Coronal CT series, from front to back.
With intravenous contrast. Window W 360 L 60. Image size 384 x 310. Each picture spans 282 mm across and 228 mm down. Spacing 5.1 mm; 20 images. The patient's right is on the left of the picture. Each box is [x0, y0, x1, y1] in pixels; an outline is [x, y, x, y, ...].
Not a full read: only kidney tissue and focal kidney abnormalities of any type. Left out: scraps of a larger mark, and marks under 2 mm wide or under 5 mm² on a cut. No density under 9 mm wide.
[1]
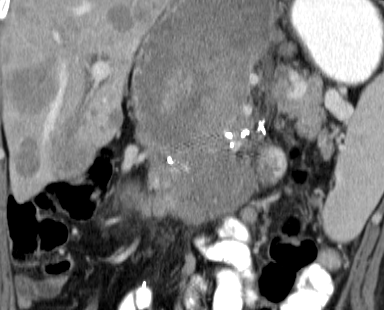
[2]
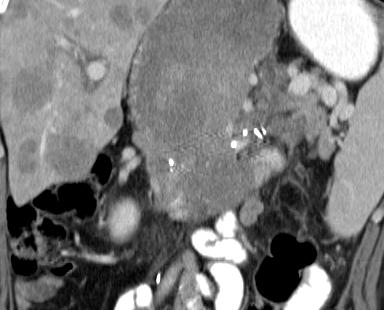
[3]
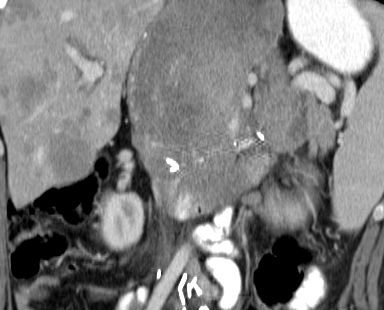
The right kidney comes into view on image 2. Left kidney: first seen on image 3. No focal abnormality is marked on images 1 to 3.
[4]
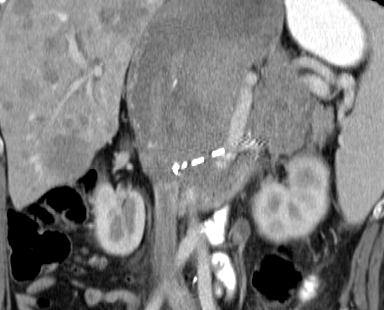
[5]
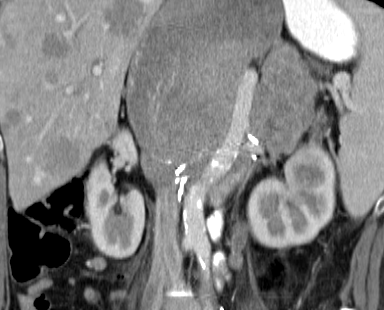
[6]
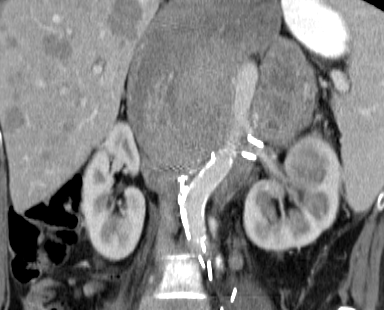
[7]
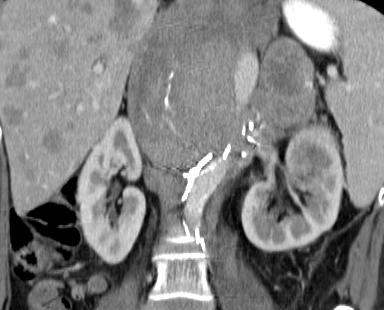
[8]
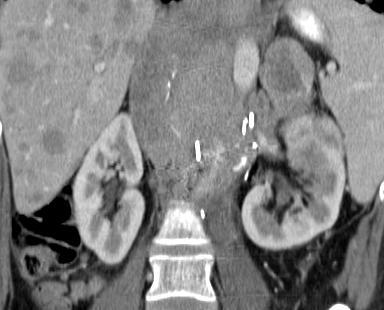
On image 7, right kidney [76, 117, 148, 265] and left kidney [240, 126, 345, 253]. No focal abnormality is marked on images 4 to 8.
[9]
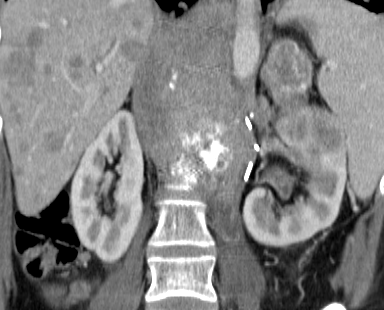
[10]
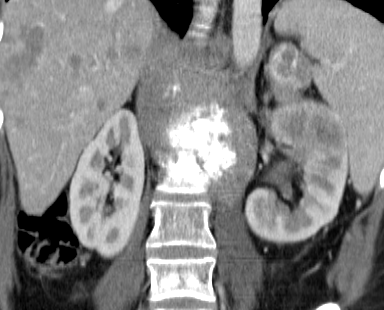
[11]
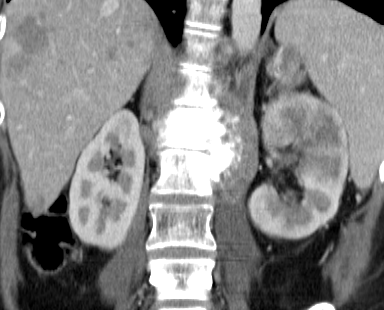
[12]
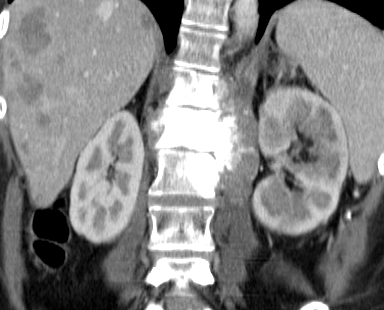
Image 12: right kidney [67, 108, 146, 245] and left kidney [251, 87, 350, 237].
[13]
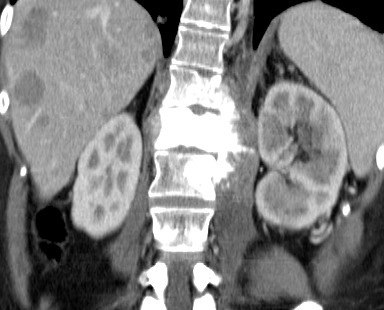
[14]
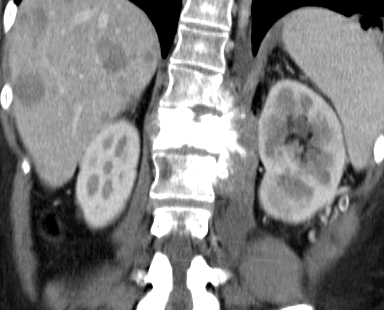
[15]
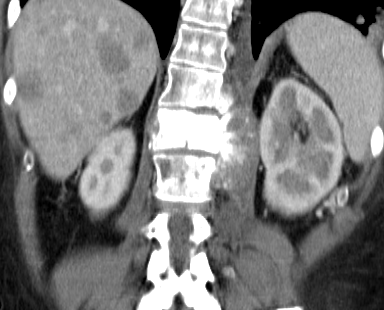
Image 13: right kidney [70, 113, 144, 239] and left kidney [255, 80, 349, 230].
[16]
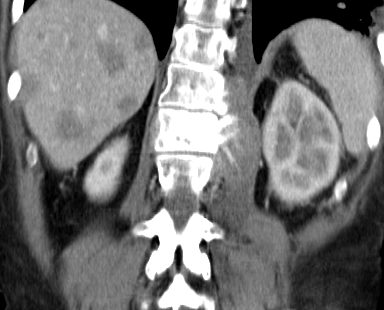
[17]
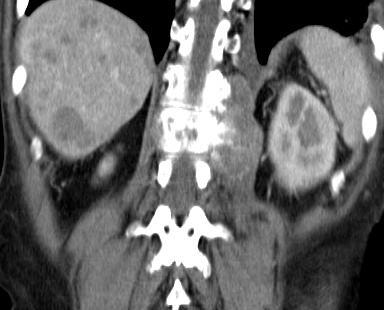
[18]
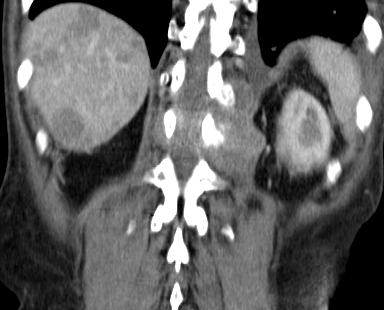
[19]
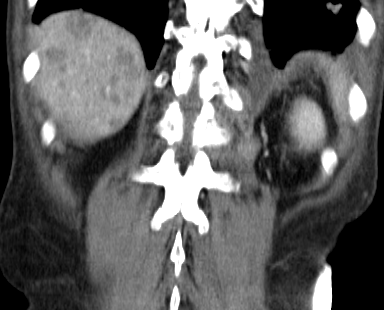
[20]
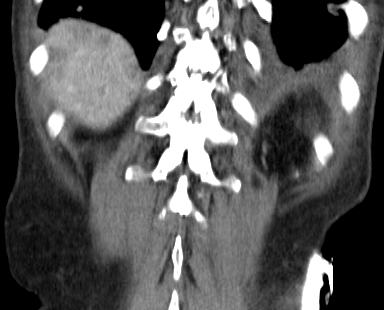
No focal abnormality is marked on images 16 to 20. The right kidney ends on image 17. Left kidney: last seen on image 19.
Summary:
The right kidney measures about 11.5 cm from pole to pole (tissue volume about 190 mL), with no marked focal abnormalities.
Left kidney: about 13.5 cm long, about 300 mL of kidney tissue.